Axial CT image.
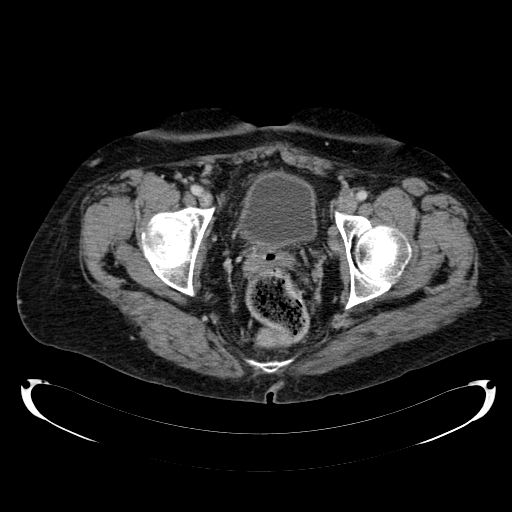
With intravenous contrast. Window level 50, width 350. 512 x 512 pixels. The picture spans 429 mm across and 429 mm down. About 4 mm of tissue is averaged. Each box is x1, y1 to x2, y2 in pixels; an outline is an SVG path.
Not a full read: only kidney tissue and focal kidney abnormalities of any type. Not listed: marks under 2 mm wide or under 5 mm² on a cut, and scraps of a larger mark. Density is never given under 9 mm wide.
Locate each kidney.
No kidney is on this slice, which lies roughly 15 cm below the level of the kidney.
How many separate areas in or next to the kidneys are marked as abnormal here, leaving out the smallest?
None.